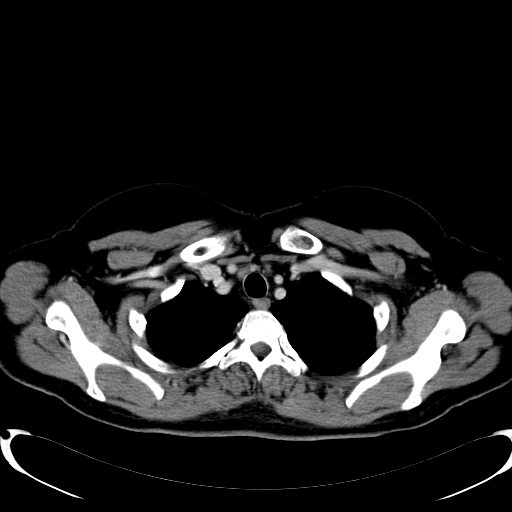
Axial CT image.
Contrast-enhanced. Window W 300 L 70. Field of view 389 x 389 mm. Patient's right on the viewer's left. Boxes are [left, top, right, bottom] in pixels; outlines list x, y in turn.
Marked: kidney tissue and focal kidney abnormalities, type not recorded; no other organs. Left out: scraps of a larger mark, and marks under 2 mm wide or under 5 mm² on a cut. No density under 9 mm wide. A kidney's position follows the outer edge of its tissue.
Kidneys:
This slice is about 22 cm above the level of the kidneys and shows no kidney.